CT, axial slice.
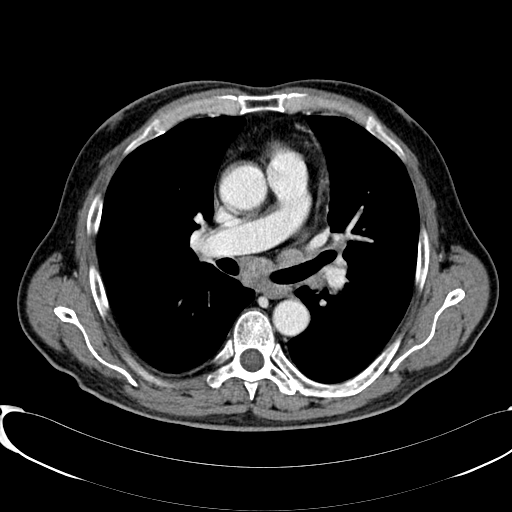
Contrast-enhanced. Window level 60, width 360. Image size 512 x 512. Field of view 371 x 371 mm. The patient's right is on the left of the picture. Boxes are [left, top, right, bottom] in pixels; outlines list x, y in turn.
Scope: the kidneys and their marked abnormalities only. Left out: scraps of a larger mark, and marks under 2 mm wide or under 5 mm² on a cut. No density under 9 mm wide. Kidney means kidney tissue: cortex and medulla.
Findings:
No kidney is on this slice, which lies about 14 cm above the level of the kidneys.